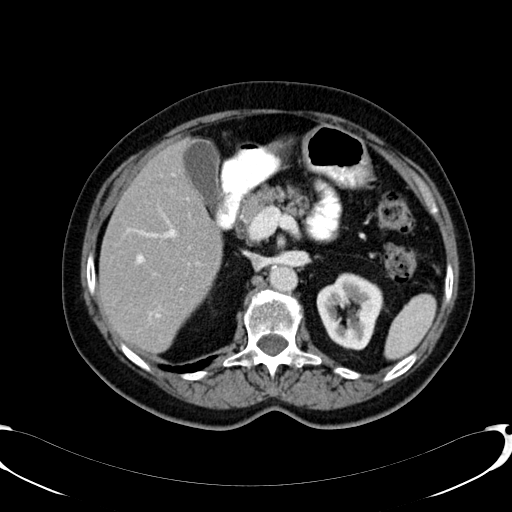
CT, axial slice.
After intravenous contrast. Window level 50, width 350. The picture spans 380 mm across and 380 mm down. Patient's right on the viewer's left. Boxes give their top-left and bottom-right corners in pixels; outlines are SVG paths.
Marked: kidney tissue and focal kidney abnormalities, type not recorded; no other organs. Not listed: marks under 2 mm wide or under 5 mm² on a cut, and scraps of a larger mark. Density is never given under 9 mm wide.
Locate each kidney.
Only the very edge of the right kidney is cut. Left kidney tissue: outline M344 274L360 276L361 278L368 280L370 283L375 284L379 288L381 292V297L383 298V305L381 306L380 313L377 316L375 329L373 330L371 340L364 349L344 348L343 346L331 340L329 335L327 334L326 328L323 326L321 316L319 315L317 305V297L319 292L322 288L333 284L335 280Z.
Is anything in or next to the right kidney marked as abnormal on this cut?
No.
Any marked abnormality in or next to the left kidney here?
No. The left kidney shows no marked focal lesion here.